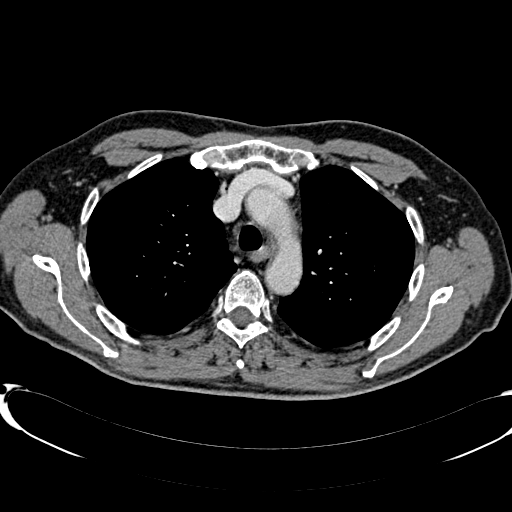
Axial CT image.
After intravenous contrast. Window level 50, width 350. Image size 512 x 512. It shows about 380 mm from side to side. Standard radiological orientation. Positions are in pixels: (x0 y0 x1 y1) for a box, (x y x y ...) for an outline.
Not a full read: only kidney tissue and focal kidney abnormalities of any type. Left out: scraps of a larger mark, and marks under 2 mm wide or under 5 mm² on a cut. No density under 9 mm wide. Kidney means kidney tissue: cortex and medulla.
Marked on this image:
No kidney is on this slice, which lies about 24 cm above the level of the kidney.